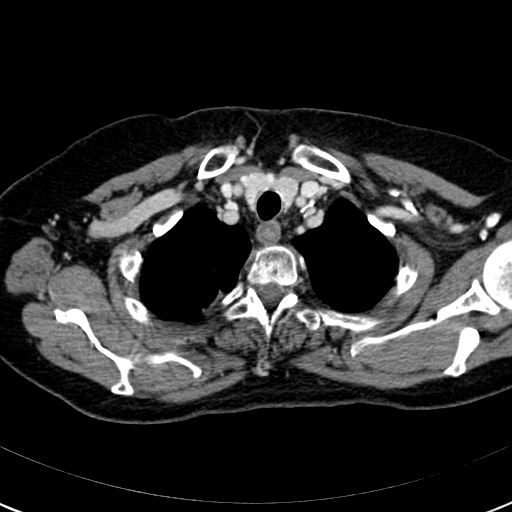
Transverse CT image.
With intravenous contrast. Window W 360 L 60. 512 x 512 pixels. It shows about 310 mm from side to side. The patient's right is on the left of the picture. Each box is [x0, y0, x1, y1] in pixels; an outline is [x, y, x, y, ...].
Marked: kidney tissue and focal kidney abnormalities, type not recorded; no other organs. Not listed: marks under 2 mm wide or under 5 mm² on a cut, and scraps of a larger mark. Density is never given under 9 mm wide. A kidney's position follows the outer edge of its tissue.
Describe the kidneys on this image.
This slice is roughly 22 cm above the level of the kidneys and shows no kidney.